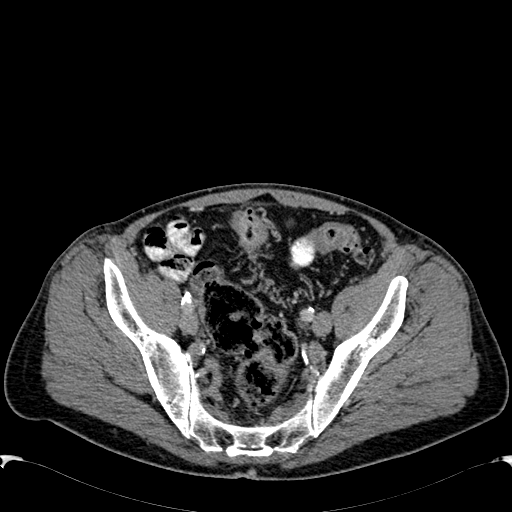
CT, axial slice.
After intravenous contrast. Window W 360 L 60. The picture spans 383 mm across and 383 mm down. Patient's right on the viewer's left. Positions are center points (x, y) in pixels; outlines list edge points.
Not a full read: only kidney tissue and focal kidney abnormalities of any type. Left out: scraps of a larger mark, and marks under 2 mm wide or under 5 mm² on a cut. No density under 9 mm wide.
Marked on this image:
The slice lies below the level of the kidneys, by about 11 cm; no kidney tissue is cut.